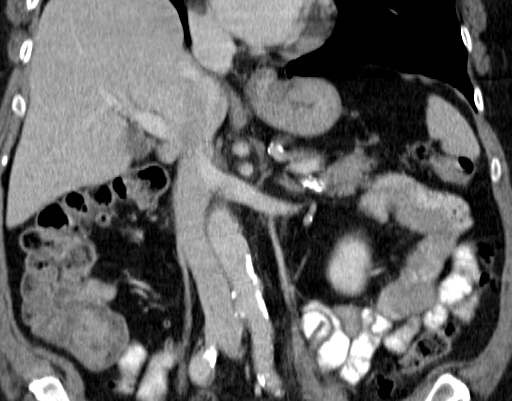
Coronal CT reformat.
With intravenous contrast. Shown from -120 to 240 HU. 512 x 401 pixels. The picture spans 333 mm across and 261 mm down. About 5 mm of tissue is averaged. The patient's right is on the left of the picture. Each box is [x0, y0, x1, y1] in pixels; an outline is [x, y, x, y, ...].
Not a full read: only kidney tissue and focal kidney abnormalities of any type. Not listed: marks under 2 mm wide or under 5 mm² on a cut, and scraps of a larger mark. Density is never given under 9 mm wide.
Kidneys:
The right kidney is not seen on this cut. Left kidney tissue: outline [347, 237, 360, 238, 362, 241, 366, 243, 369, 252, 369, 266, 365, 274, 366, 281, 364, 287, 361, 292, 355, 295, 344, 294, 338, 291, 334, 287, 328, 275, 329, 263, 339, 242].
No lesion is recorded in the left kidney on this cut.